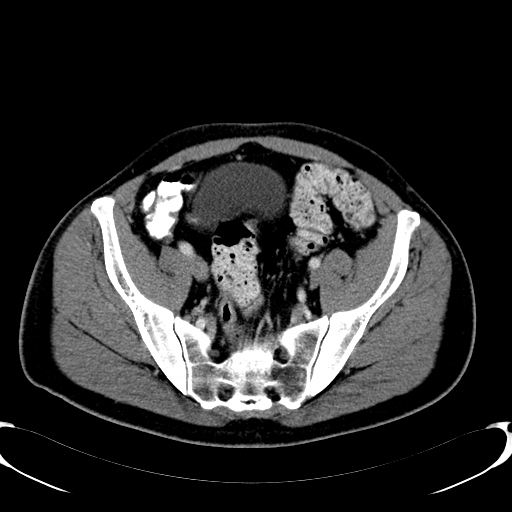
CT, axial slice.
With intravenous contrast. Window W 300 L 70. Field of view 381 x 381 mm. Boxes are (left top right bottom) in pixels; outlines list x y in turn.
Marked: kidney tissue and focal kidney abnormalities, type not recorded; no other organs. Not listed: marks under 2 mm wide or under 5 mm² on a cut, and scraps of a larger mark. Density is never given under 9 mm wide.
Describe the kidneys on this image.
No kidney is on this slice, which lies about 12 cm below the level of the kidneys.